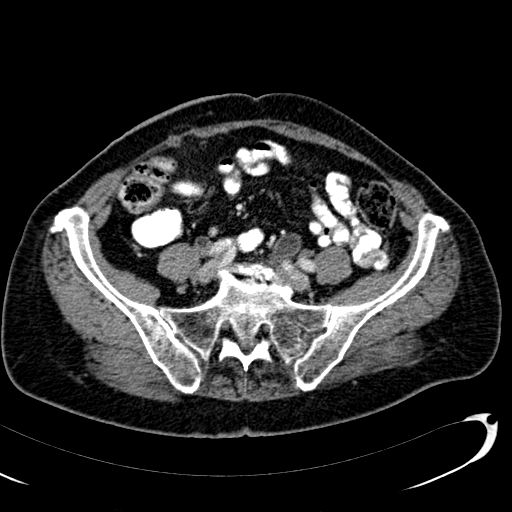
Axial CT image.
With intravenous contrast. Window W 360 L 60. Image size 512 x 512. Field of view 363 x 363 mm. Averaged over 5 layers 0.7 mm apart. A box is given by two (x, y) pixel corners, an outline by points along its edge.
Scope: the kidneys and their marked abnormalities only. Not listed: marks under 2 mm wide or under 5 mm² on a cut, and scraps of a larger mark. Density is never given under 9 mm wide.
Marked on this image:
The slice lies below the level of the kidneys, by roughly 4 cm; no kidney tissue is cut.